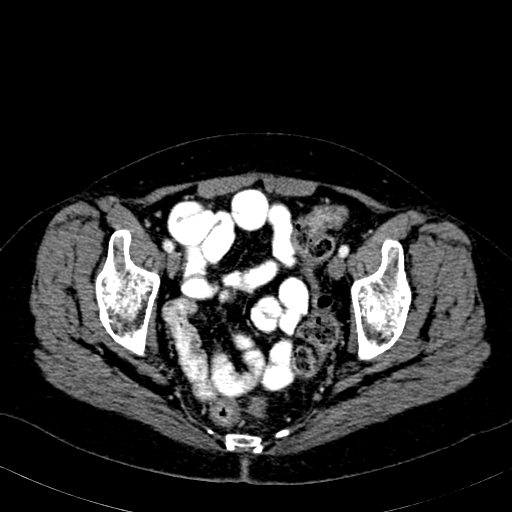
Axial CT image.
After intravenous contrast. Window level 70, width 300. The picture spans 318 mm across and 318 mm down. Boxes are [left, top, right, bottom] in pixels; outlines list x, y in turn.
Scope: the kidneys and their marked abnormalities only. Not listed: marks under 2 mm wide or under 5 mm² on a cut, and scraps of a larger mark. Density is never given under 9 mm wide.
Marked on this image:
No kidney is on this slice, which lies roughly 16 cm below the level of the kidneys.